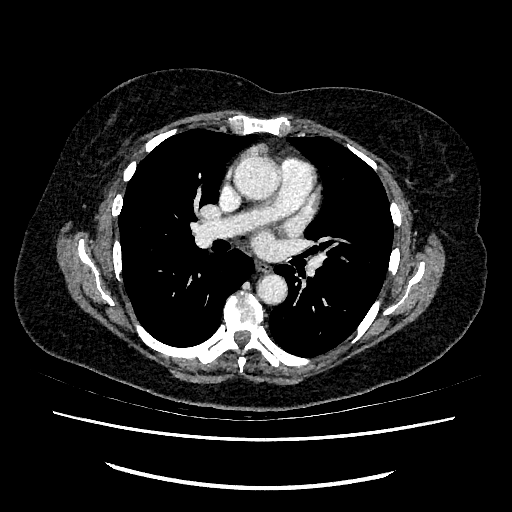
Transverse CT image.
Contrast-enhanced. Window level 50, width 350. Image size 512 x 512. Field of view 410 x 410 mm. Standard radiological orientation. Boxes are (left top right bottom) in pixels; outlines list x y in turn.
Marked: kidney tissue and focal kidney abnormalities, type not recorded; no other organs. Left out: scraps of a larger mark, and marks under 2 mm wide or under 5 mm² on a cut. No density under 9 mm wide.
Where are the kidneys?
This slice is about 12 cm above the level of the kidneys and shows no kidney.
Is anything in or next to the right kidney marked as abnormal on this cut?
No.
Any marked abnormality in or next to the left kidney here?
No.